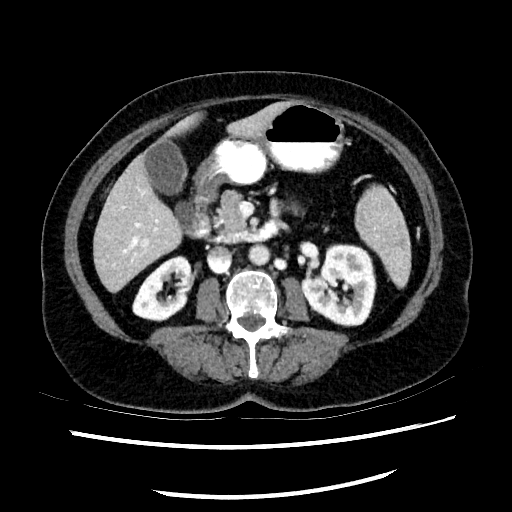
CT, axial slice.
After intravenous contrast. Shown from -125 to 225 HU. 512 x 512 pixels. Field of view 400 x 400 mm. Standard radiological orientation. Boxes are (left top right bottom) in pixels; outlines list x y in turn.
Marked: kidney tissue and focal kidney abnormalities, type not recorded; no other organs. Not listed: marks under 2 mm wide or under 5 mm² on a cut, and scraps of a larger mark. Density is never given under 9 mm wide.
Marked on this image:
Right kidney (131 255 193 322). Left kidney (300 243 378 327).
No focal abnormality is recorded in the left kidney on this cut.